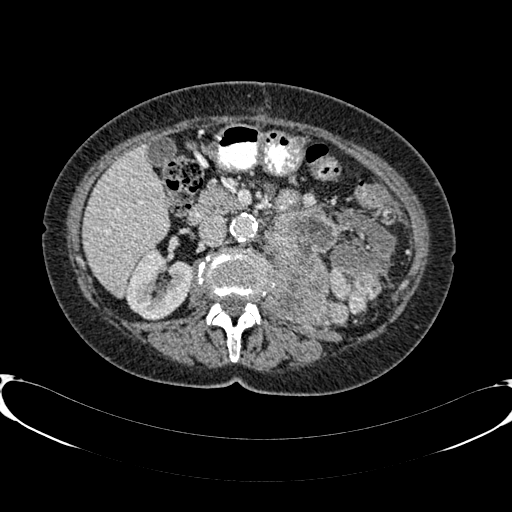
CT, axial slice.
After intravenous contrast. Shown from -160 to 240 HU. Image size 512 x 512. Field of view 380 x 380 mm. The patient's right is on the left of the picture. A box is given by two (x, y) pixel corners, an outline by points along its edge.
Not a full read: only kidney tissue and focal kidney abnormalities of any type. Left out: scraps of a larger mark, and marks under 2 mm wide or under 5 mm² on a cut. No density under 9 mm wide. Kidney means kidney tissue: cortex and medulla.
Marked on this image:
Right kidney tissue: outline (154, 251) (158, 251) (160, 255) (163, 257) (164, 268) (159, 273) (158, 278) (154, 283) (154, 288) (152, 289) (153, 298) (158, 298) (166, 290) (168, 283) (170, 282) (172, 278) (170, 274) (170, 268) (172, 265) (177, 263) (177, 261) (181, 261) (182, 263) (189, 265) (193, 269) (193, 282) (191, 283) (190, 290) (187, 293) (185, 300) (170, 315) (158, 320) (147, 320) (141, 317) (139, 314) (135, 313) (129, 306) (127, 299) (127, 288) (137, 265) (148, 253). There is no left kidney.
The right kidney shows no marked focal lesion here.